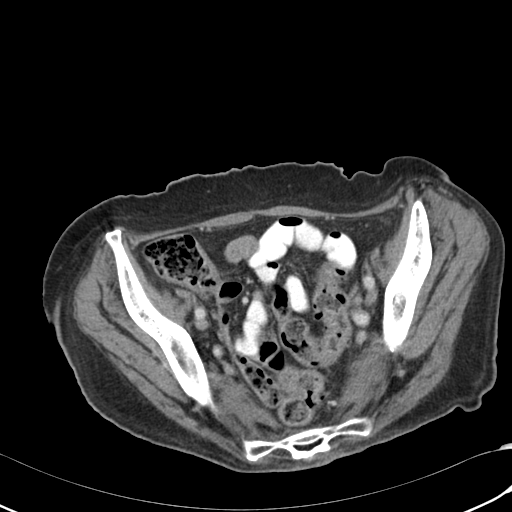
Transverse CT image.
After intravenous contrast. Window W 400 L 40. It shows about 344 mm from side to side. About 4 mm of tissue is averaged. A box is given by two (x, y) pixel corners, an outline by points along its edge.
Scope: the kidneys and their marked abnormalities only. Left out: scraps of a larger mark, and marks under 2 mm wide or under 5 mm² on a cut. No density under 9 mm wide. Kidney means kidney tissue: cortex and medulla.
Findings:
No kidney is on this slice, which lies roughly 10 cm below the level of the kidneys.